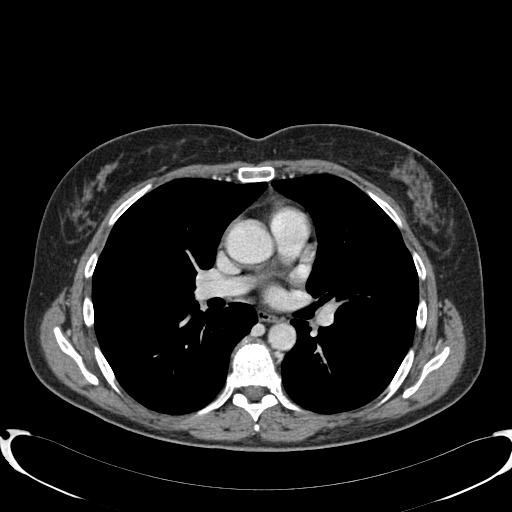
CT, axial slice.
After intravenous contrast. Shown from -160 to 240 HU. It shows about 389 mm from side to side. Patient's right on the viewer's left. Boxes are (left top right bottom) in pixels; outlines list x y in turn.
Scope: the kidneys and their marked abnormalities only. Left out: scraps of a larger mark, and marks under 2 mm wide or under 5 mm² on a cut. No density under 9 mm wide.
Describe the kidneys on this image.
No kidney is on this slice, which lies about 12 cm above the level of the kidneys.